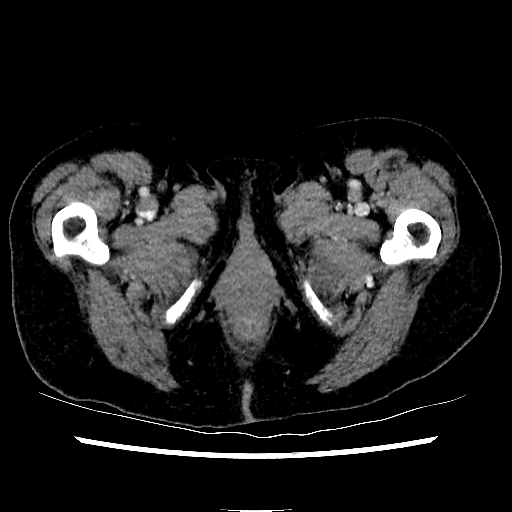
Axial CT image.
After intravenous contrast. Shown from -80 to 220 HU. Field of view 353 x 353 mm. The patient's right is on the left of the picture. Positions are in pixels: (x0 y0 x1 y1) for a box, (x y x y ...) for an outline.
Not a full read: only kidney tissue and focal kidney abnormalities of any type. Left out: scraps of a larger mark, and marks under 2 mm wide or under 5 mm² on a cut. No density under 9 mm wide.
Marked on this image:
This slice is about 21 cm below the level of the kidneys and shows no kidney.